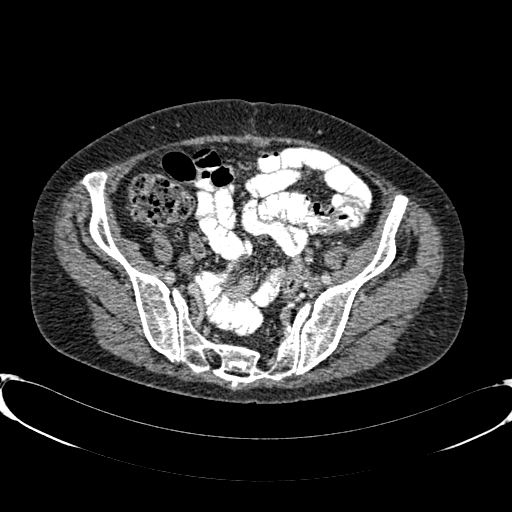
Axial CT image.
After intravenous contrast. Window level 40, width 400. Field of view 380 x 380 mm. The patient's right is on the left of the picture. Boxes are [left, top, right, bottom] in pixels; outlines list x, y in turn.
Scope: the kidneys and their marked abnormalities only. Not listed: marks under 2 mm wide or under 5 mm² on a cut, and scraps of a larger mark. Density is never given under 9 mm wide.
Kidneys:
The slice lies below the level of the kidney, by roughly 6 cm; no kidney tissue is cut.